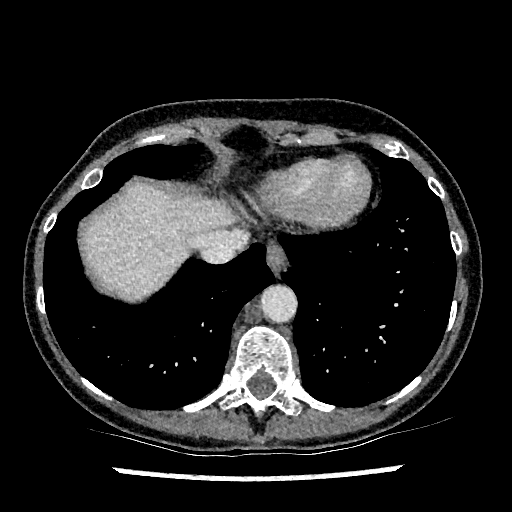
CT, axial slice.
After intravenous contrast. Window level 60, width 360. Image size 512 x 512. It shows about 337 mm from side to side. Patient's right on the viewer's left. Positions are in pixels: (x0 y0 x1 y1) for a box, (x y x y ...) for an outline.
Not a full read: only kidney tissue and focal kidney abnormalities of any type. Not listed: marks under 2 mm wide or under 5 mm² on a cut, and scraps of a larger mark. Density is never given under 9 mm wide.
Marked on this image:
This slice is about 3 cm above the level of the kidneys and shows no kidney.